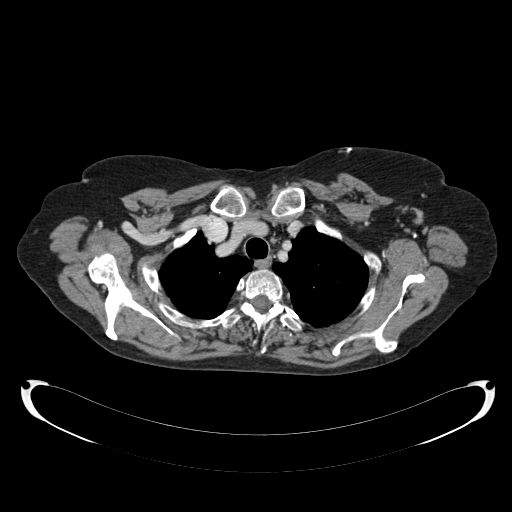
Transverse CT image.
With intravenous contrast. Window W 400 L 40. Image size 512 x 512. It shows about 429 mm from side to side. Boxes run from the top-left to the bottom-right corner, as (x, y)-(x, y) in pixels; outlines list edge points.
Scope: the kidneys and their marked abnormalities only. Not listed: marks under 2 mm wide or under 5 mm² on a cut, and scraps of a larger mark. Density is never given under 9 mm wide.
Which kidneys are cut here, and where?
This slice is about 21 cm above the level of the kidney and shows no kidney.
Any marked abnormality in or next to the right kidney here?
No.
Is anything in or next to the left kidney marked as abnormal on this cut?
No.